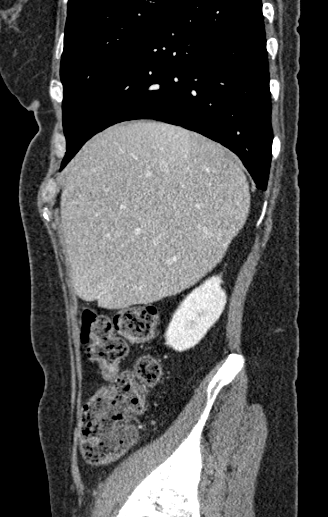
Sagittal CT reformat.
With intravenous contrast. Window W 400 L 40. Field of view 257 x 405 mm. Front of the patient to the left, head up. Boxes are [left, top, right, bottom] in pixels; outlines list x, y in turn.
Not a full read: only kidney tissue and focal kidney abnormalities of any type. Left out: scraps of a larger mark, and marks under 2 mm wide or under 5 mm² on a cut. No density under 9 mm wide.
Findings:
Right kidney [165, 278, 227, 351].
No focal abnormality is marked in the right kidney on this image.